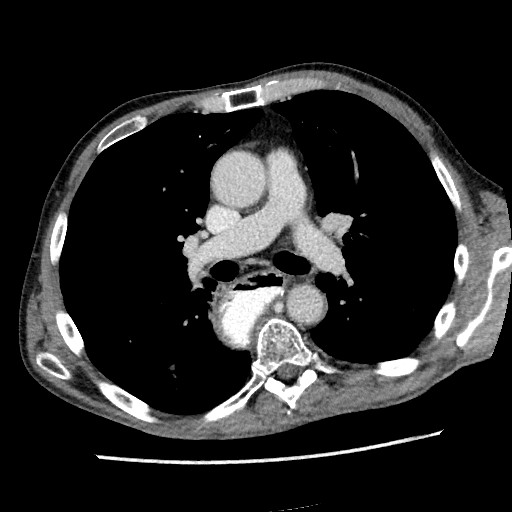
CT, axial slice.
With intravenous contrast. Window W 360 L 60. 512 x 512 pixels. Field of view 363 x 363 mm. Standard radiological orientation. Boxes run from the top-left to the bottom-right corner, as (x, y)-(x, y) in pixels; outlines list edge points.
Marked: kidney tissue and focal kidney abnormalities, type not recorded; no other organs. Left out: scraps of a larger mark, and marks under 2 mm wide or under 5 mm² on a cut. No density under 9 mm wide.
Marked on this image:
The slice lies above the level of the kidneys, by about 11 cm; no kidney tissue is cut.